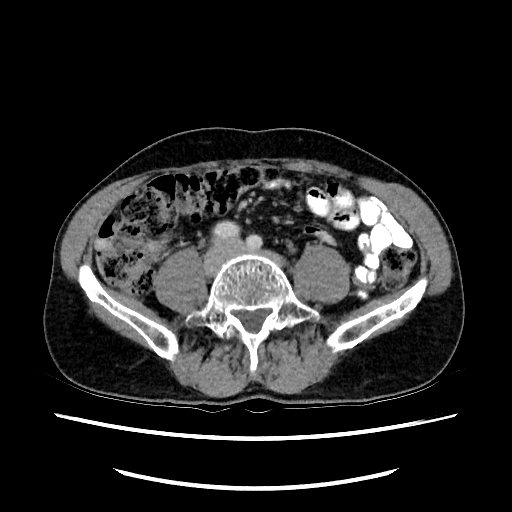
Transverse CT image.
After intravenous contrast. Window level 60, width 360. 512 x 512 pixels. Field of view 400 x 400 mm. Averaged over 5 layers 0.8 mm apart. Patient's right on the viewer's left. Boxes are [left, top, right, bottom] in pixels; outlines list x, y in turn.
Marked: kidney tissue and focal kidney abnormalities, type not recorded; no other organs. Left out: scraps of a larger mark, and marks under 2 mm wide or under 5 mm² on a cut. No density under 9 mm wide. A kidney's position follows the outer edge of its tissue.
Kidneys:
This slice is about 5 cm below the level of the kidneys and shows no kidney.